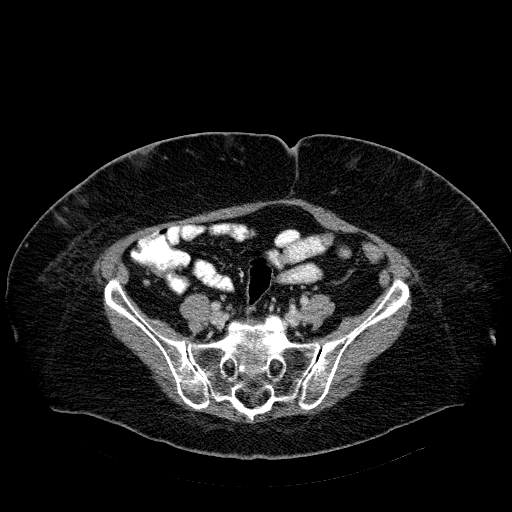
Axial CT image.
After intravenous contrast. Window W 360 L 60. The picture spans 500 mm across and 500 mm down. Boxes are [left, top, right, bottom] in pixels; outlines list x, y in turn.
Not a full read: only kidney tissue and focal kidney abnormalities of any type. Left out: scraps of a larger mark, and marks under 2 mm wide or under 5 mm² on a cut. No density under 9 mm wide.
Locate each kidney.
The slice lies below the level of the kidneys, by about 10 cm; no kidney tissue is cut.
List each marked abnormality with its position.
None.